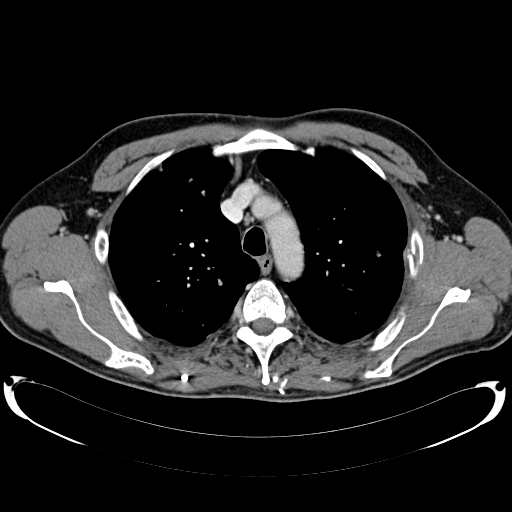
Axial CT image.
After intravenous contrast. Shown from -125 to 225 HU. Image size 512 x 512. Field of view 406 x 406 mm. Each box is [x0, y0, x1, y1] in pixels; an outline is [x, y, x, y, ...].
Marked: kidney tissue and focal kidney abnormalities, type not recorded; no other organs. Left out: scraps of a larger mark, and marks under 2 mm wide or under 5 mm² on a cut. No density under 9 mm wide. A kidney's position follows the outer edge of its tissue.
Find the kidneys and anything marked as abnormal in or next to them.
No kidney is on this slice, which lies about 22 cm above the level of the kidneys.